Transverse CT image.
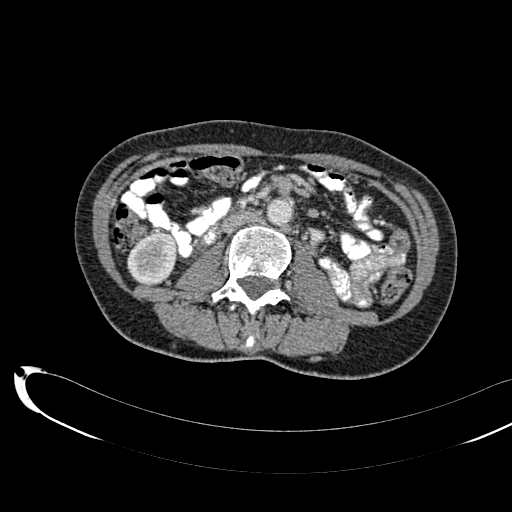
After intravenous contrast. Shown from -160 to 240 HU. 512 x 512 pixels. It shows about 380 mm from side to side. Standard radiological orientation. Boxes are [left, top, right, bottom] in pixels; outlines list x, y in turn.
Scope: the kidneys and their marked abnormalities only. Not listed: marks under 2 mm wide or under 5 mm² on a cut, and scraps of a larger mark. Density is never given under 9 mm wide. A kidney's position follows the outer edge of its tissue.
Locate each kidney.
Right kidney tissue: [126, 231, 179, 286], cut through its lower third. The left kidney is not seen on this cut.
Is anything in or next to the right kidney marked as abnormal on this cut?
No. No focal abnormality is marked in the right kidney on this image.
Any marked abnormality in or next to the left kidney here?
No.